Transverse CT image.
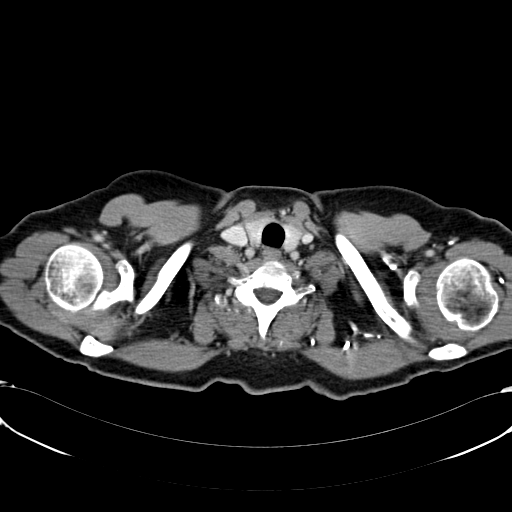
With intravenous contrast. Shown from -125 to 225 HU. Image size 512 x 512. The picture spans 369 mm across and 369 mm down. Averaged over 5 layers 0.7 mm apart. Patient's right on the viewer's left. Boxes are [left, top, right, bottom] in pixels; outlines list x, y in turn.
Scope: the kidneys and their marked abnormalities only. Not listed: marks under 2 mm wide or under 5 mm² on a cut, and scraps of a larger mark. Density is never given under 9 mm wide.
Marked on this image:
No kidney is on this slice, which lies roughly 25 cm above the level of the kidneys.